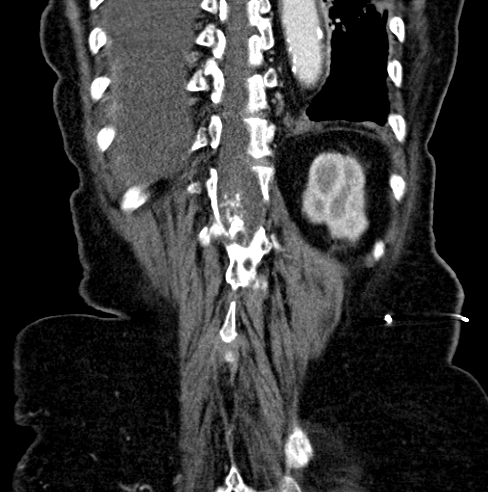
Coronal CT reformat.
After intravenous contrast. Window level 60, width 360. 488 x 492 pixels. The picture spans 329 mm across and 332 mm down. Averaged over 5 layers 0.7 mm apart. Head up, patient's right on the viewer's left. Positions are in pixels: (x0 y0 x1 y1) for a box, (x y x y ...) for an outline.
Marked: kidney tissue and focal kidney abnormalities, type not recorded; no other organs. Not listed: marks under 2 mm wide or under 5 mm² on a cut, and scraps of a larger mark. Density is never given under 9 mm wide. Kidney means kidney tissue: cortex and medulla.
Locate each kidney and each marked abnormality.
The right kidney is not seen on this cut. Left kidney tissue: outline (325 153 336 153 345 157 352 158 362 167 364 171 365 216 367 219 367 228 357 241 350 241 344 238 335 237 331 233 330 229 324 223 316 223 311 220 304 210 304 194 309 179 310 168 315 159 319 155).
No lesion is recorded in the left kidney on this cut.